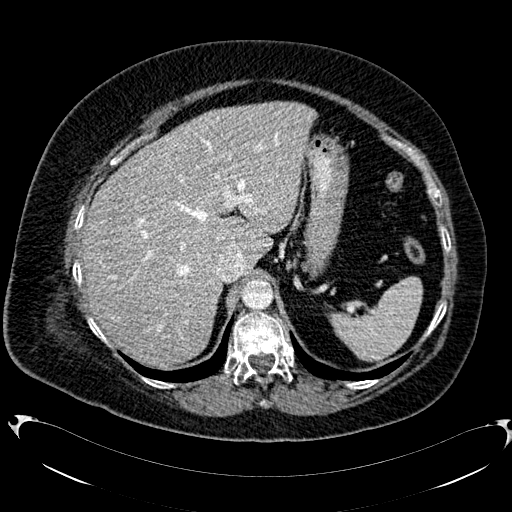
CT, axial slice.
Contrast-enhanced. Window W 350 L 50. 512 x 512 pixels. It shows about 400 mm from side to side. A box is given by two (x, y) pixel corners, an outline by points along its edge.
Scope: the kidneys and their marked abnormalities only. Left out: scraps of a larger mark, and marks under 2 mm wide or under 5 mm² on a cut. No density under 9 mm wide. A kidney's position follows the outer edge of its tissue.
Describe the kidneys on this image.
This slice is less than 3 cm above the level of the kidneys and shows no kidney.